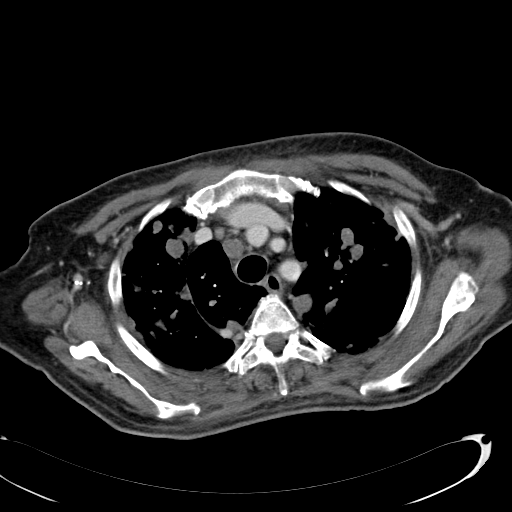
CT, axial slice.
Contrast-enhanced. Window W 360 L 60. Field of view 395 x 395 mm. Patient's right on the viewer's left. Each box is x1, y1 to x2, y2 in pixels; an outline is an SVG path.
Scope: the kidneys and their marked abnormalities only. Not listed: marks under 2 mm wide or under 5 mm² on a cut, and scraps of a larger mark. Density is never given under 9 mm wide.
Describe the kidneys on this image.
The slice lies above the level of the kidneys, by roughly 20 cm; no kidney tissue is cut.